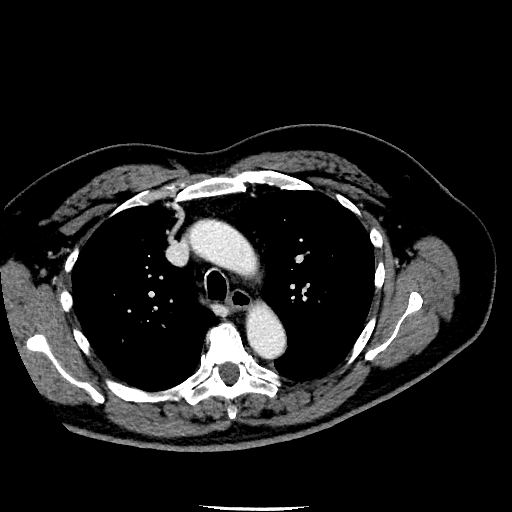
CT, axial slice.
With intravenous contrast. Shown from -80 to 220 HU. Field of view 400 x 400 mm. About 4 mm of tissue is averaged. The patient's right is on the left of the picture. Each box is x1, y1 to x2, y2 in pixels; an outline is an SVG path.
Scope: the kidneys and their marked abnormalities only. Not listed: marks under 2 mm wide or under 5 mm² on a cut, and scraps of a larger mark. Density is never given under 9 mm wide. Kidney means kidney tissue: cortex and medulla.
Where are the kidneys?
No kidney is on this slice, which lies about 16 cm above the level of the kidney.
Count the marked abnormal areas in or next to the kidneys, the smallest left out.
None.